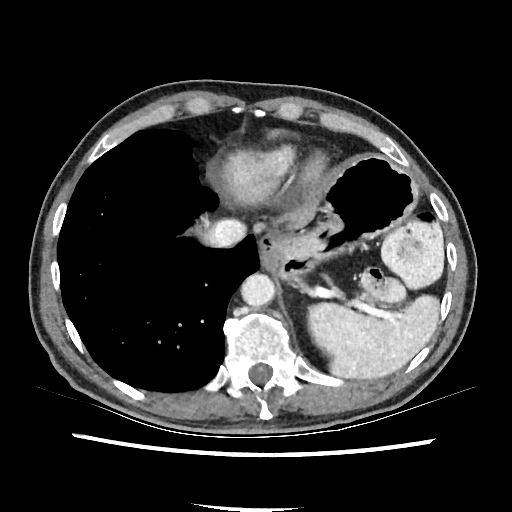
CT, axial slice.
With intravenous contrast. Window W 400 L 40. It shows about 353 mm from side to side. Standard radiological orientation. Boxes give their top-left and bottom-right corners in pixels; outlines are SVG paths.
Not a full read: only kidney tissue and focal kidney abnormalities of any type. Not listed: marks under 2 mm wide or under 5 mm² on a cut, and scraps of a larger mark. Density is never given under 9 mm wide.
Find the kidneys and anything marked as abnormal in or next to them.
No kidney is on this slice, which lies less than 3 cm above the level of the kidneys.